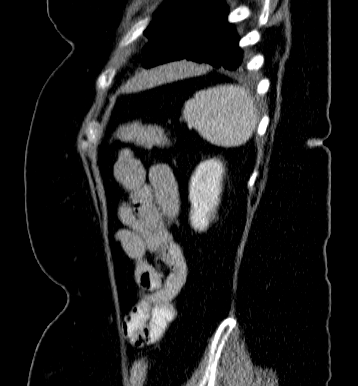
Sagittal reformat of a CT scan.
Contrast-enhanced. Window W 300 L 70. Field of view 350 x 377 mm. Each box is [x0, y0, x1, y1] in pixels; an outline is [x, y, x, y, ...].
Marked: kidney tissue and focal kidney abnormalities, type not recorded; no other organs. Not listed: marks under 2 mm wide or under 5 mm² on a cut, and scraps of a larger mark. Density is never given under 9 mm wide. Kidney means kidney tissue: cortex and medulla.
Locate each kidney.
The left renal parenchyma is at [188, 158, 227, 231].
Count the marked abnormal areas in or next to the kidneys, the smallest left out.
None.
No lesion is recorded in the left kidney on this cut.